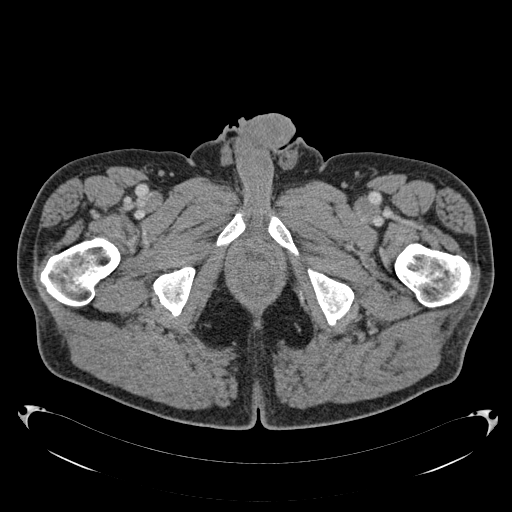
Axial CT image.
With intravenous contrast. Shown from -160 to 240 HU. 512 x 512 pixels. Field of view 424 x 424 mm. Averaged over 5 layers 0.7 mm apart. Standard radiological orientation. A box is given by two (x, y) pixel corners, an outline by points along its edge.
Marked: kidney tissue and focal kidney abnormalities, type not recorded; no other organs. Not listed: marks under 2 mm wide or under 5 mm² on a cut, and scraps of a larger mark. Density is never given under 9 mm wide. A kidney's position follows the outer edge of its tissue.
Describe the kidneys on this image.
This slice is about 23 cm below the level of the kidney and shows no kidney.